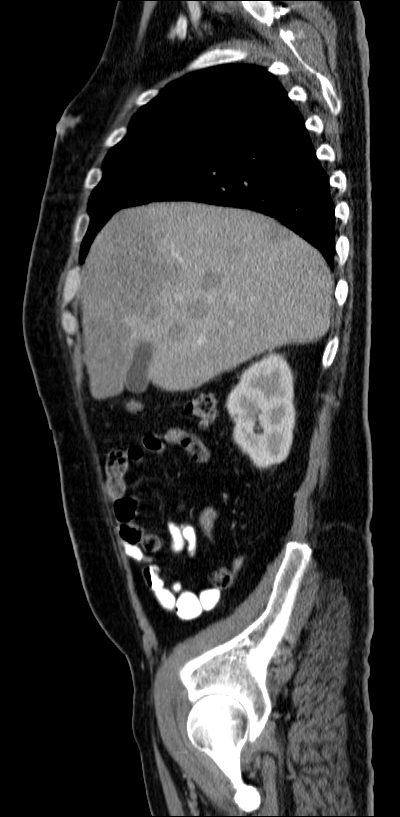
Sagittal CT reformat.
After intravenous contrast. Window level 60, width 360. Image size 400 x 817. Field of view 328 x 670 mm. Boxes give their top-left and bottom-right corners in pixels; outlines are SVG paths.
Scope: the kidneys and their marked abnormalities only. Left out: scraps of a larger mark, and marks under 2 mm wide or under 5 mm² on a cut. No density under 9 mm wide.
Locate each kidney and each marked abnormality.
The right renal parenchyma is at x1=225 y1=351 x2=297 y2=469.